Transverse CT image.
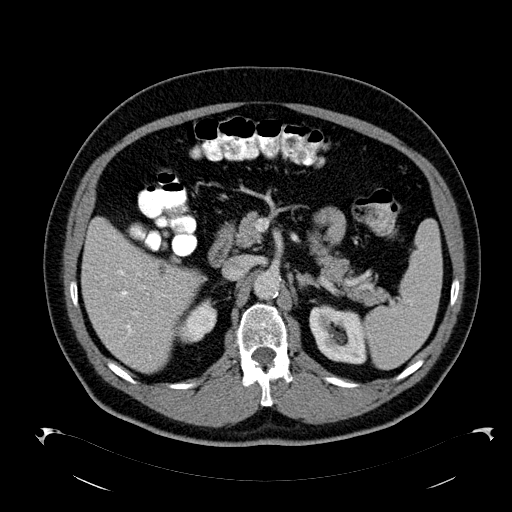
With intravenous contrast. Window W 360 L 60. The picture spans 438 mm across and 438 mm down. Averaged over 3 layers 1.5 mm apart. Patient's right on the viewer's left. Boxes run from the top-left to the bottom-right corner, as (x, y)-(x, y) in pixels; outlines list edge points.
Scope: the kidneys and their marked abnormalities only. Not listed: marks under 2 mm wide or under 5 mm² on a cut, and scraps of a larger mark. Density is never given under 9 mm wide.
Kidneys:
The right renal parenchyma is at (177, 303)-(219, 343); the slice crosses its upper pole. Left kidney (307, 306)-(368, 367); the slice crosses its upper pole.
No focal abnormality is marked in either kidney on this image.